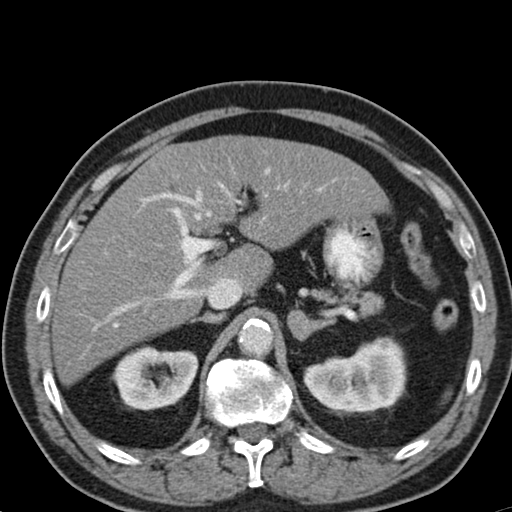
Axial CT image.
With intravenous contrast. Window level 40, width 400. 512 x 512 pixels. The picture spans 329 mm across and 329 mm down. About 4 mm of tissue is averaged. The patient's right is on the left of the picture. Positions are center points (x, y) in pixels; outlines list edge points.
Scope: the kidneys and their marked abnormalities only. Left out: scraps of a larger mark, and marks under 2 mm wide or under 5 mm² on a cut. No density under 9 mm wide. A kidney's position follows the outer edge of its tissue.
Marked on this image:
Right kidney tissue: outline (140, 349) (150, 349) (159, 352) (188, 351) (193, 353) (197, 357) (198, 373) (192, 381) (187, 393) (185, 392) (182, 395) (175, 404) (143, 410) (134, 408) (123, 400) (115, 380) (115, 372) (118, 368) (120, 360) (131, 352); the slice crosses its upper third. Left kidney tissue: outline (380, 339) (385, 339) (381, 344) (384, 348) (388, 346) (389, 341) (397, 345) (403, 358) (402, 382) (405, 384) (403, 384) (401, 387) (401, 388) (403, 390) (400, 391) (396, 398) (396, 403) (392, 404) (389, 407) (378, 408) (374, 411) (348, 411) (345, 409) (334, 409) (316, 397) (309, 390) (304, 381) (304, 373) (308, 369) (313, 368) (325, 361) (345, 359) (354, 356) (357, 353) (357, 351); the slice crosses its upper third.
The left kidney has a focal lesion of 5 mm, anterolateral part, at center (385, 344).
No focal lesion is recorded in the right kidney on this cut.